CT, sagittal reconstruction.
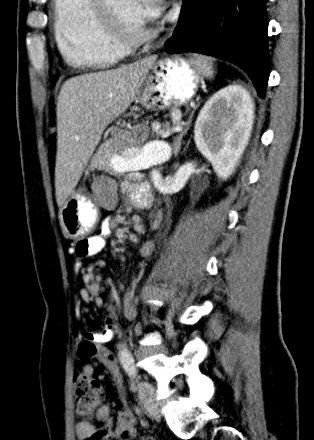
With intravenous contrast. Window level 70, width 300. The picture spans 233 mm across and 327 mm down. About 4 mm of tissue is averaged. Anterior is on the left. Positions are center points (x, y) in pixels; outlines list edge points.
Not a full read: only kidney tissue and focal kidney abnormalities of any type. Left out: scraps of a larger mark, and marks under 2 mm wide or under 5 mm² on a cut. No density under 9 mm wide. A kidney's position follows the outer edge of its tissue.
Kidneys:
Left kidney tissue: outline (233, 83) (242, 84) (249, 90) (254, 103) (255, 117) (253, 131) (248, 146) (245, 149) (237, 168) (231, 177) (222, 180) (217, 176) (211, 164) (196, 147) (194, 140) (195, 123) (204, 104) (216, 92) (227, 85).
The left kidney shows no marked abnormality here.